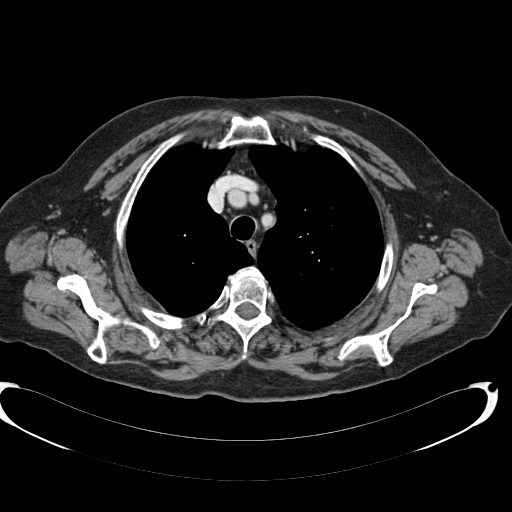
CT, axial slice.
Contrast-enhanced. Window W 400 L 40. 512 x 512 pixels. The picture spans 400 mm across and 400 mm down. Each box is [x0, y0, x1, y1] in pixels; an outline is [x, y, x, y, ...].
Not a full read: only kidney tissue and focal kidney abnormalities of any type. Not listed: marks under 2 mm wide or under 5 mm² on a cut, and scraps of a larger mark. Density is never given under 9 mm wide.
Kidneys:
No kidney is on this slice, which lies about 25 cm above the level of the kidneys.